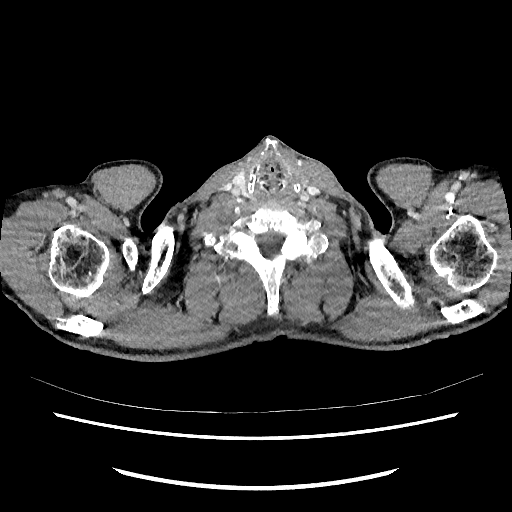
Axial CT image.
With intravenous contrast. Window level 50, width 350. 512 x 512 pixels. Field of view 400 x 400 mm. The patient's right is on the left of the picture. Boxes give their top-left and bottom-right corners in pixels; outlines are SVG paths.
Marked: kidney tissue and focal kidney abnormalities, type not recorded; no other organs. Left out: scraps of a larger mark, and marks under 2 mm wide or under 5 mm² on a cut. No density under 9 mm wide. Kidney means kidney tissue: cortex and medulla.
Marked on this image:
The slice lies above the level of the kidneys, by about 29 cm; no kidney tissue is cut.